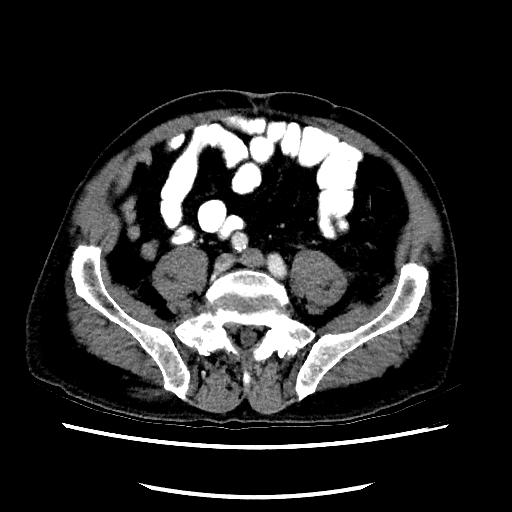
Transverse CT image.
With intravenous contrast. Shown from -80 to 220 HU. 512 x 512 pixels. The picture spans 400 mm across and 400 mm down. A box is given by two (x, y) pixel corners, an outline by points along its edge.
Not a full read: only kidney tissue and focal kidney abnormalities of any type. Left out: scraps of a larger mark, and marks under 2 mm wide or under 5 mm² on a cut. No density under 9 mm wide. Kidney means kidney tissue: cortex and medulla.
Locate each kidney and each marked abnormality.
No kidney is on this slice, which lies roughly 6 cm below the level of the kidneys.